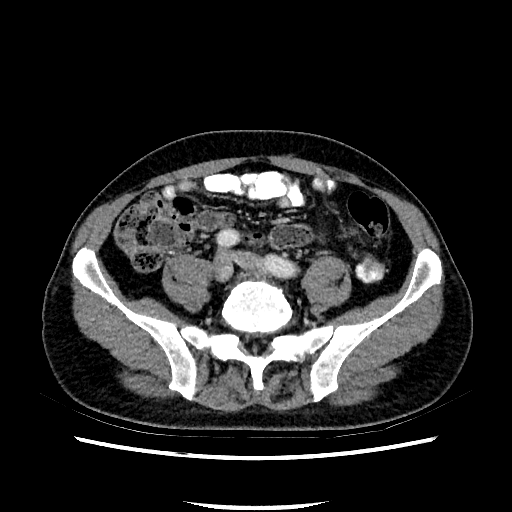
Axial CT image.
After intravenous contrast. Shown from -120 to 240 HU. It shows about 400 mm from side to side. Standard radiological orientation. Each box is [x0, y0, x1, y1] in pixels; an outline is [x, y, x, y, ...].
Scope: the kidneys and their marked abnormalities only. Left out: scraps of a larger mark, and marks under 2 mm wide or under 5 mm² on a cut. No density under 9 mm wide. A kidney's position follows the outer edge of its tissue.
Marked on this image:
This slice is roughly 8 cm below the level of the kidneys and shows no kidney.